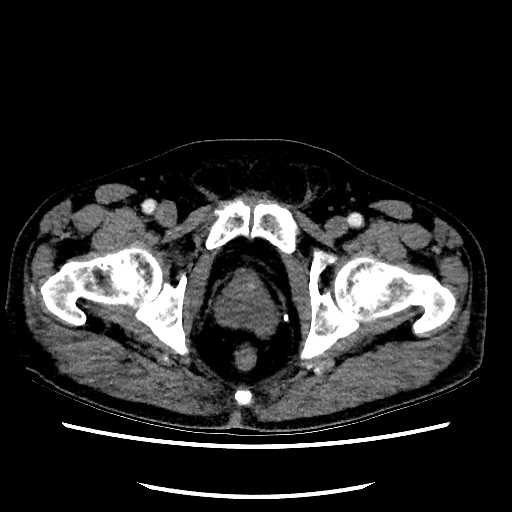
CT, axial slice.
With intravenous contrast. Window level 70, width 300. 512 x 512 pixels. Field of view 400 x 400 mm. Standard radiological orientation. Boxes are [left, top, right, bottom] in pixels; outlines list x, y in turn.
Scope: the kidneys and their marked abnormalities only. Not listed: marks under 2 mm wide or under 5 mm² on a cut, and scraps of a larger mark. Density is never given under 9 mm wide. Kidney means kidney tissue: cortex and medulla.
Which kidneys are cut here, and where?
This slice is about 19 cm below the level of the kidneys and shows no kidney.
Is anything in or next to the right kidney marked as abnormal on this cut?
No.
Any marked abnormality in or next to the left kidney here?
No.